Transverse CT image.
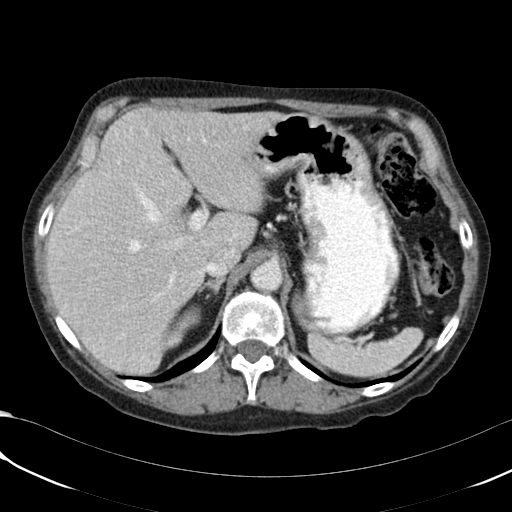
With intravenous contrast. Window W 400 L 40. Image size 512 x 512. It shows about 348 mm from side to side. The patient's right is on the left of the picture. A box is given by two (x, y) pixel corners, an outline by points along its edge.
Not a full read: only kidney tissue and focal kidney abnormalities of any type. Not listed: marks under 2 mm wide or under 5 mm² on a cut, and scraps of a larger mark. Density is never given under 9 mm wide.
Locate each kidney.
Right kidney tissue: (164, 312)-(198, 348), cut through its upper pole. The left kidney is not seen on this cut.
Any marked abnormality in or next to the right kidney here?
No. No focal abnormality is marked in the right kidney on this image.
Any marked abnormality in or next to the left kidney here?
No.